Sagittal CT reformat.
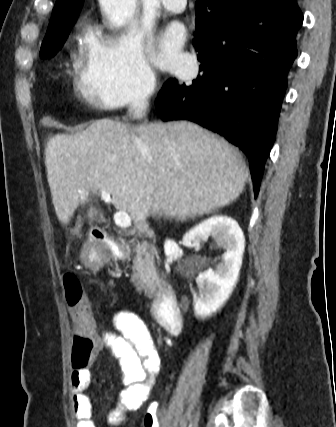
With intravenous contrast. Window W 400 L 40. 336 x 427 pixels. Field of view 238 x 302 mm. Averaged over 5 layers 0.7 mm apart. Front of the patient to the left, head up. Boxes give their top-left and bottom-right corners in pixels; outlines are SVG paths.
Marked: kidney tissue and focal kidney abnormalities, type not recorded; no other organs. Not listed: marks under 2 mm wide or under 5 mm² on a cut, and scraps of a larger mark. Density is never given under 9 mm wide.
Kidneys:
The right renal parenchyma is at x1=182 y1=214 x2=247 y2=319.
The right kidney shows no marked abnormality here.